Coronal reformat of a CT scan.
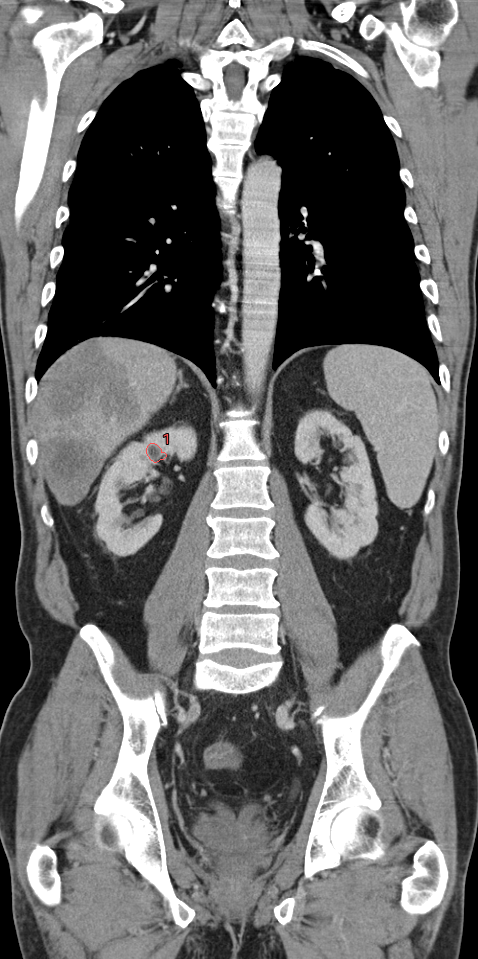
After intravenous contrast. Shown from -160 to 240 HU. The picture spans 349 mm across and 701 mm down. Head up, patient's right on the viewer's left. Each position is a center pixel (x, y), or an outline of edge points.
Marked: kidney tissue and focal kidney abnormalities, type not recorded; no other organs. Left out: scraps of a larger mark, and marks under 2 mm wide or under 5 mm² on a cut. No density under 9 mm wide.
Right kidney tissue: outline (180, 427) (190, 428) (194, 432) (196, 438) (196, 449) (193, 456) (189, 460) (181, 460) (176, 456) (166, 456) (161, 454) (157, 447) (150, 446) (148, 452) (150, 456) (157, 463) (152, 464) (149, 467) (148, 471) (141, 480) (139, 480) (130, 487) (122, 490) (119, 493) (119, 498) (122, 503) (122, 512) (124, 516) (123, 527) (125, 529) (133, 527) (134, 525) (138, 524) (149, 516) (156, 514) (160, 514) (161, 516) (159, 529) (140, 550) (129, 556) (118, 556) (108, 548) (97, 532) (98, 516) (96, 512) (96, 501) (100, 485) (104, 476) (115, 461) (115, 459) (126, 447) (133, 443) (143, 441) (150, 434) (168, 428). Left kidney tissue: outline (315, 410) (329, 412) (344, 423) (354, 435) (361, 439) (370, 460) (372, 478) (375, 484) (376, 502) (378, 505) (378, 514) (376, 517) (376, 520) (378, 522) (378, 533) (371, 544) (363, 547) (353, 558) (348, 560) (338, 559) (331, 555) (312, 533) (306, 521) (306, 513) (312, 501) (319, 502) (327, 513) (330, 521) (333, 518) (333, 513) (335, 511) (347, 509) (347, 490) (342, 480) (342, 473) (349, 466) (350, 464) (348, 460) (348, 452) (344, 448) (342, 443) (335, 438) (325, 436) (320, 441) (320, 456) (311, 460) (307, 464) (302, 463) (295, 453) (295, 439) (298, 424) (304, 416).
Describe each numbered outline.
1. Focal lesion of the right kidney, 14 by 10 mm, mean about 5 HU, near water density, darker than the nearby kidney tissue (about 115 HU).